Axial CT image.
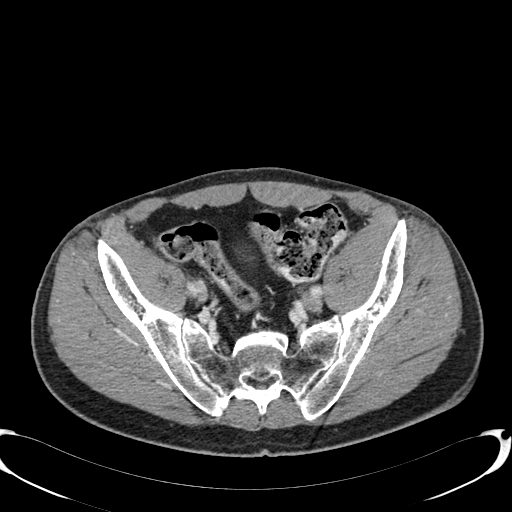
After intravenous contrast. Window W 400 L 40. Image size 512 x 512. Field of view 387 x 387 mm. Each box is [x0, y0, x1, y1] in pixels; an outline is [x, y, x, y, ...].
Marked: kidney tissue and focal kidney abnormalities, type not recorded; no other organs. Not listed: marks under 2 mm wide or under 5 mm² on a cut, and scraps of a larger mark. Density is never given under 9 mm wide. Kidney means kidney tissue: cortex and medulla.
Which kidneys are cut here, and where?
No kidney is on this slice, which lies about 15 cm below the level of the kidney.
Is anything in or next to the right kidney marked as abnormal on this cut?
No.
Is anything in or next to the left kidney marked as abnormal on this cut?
No.